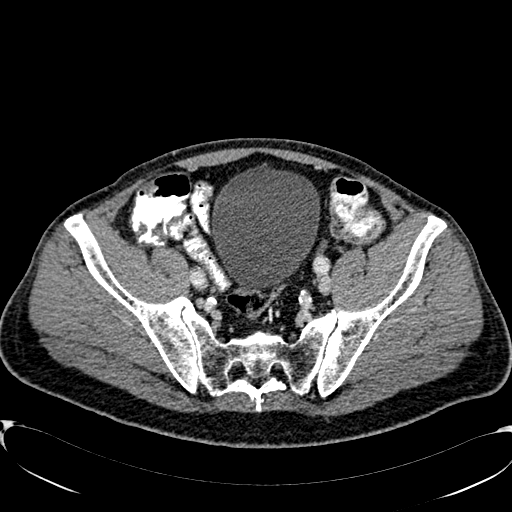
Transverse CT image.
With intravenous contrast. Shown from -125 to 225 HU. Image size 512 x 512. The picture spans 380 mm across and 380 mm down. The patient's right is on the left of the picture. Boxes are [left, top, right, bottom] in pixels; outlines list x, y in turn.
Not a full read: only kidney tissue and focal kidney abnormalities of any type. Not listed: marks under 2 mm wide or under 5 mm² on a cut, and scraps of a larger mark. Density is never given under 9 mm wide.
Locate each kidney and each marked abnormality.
This slice is roughly 11 cm below the level of the kidney and shows no kidney.